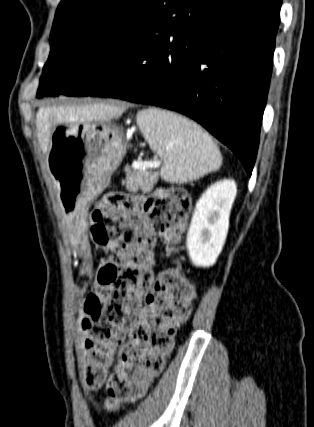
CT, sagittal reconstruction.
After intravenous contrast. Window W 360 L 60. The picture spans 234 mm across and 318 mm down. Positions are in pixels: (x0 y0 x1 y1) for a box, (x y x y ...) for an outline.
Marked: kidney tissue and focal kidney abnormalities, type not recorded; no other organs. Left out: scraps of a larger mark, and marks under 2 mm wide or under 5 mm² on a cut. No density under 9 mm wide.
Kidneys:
Left kidney (184 177 239 270).
No focal abnormality is recorded in the left kidney on this cut.